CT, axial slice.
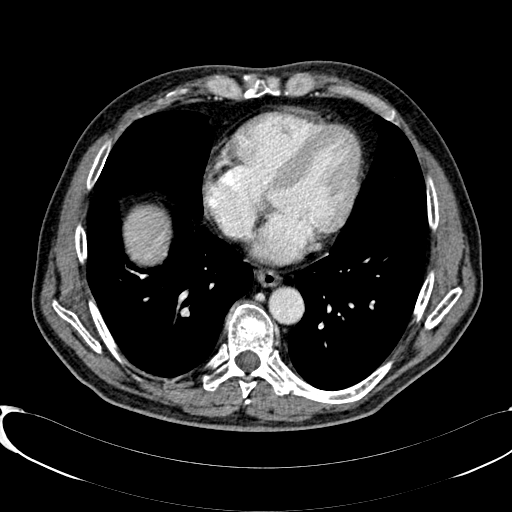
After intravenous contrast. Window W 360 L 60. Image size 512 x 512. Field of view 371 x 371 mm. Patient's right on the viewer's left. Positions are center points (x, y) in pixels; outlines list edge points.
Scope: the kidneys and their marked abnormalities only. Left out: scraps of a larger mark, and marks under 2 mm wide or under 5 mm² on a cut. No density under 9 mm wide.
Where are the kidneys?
The slice lies above the level of the kidneys, by roughly 9 cm; no kidney tissue is cut.
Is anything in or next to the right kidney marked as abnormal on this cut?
No.
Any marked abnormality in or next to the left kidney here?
No.